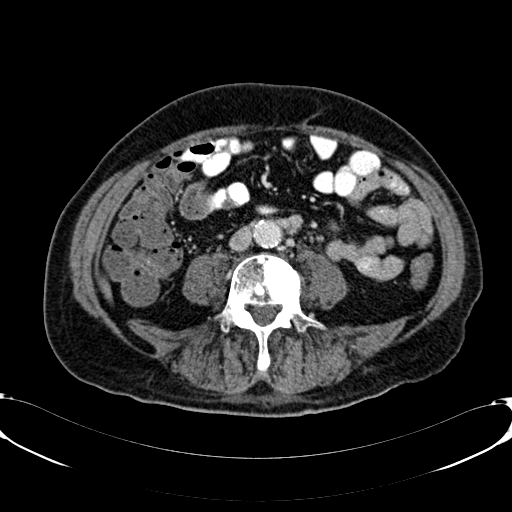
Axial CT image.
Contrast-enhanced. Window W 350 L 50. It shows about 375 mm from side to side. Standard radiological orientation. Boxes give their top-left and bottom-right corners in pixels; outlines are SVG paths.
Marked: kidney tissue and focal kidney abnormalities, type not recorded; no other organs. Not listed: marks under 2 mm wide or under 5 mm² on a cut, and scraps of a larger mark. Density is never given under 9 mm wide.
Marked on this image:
This slice is less than 3 cm below the level of the kidneys and shows no kidney.